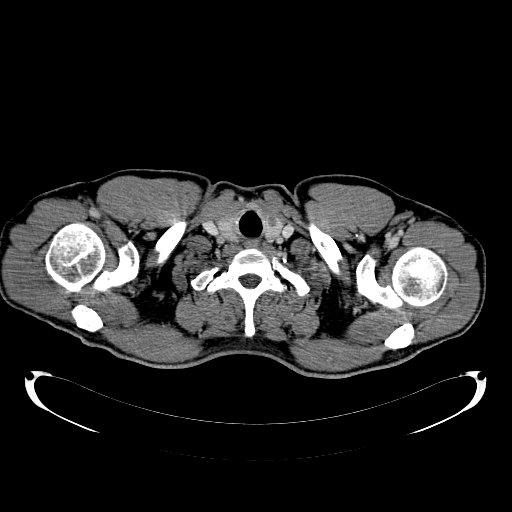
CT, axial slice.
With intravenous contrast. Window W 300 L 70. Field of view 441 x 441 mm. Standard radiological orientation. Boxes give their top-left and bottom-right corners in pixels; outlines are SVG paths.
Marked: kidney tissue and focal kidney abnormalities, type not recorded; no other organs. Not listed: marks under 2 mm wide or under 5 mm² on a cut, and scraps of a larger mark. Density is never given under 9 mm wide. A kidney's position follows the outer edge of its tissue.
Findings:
No kidney is on this slice, which lies roughly 30 cm above the level of the kidneys.